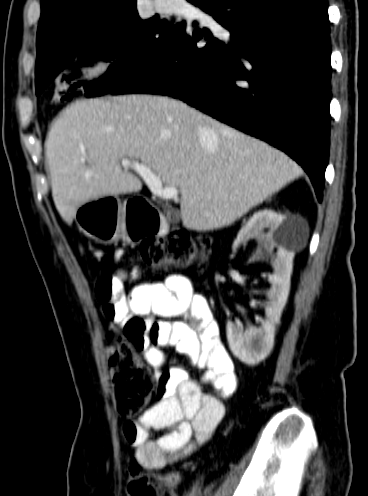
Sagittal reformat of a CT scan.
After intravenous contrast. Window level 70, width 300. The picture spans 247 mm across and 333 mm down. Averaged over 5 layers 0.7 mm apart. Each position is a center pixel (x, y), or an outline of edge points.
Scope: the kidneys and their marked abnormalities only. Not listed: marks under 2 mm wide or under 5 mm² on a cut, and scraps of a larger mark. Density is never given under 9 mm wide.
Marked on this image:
Right kidney tissue: in two parts, outline (279, 246) (283, 246) (287, 250) (291, 250) (294, 253) (289, 295) (280, 321) (278, 324) (274, 326) (276, 328) (276, 336) (270, 354) (258, 364) (249, 366) (234, 355) (228, 342) (227, 326) (255, 326) (257, 322) (263, 318) (266, 309) (270, 278) and outline (269, 209) (273, 209) (277, 212) (286, 213) (286, 218) (273, 234) (275, 246) (260, 246) (254, 241) (250, 241) (243, 246) (233, 247) (235, 239) (243, 226) (250, 219) (250, 217) (253, 216) (255, 212).
The right kidney has a focal lesion of 28 mm, posterior upper third, at center (291, 232); mean about 10 HU, close to water in density. Focal lesion of the right kidney, at center (275, 326); smaller than 5 mm in this plane.